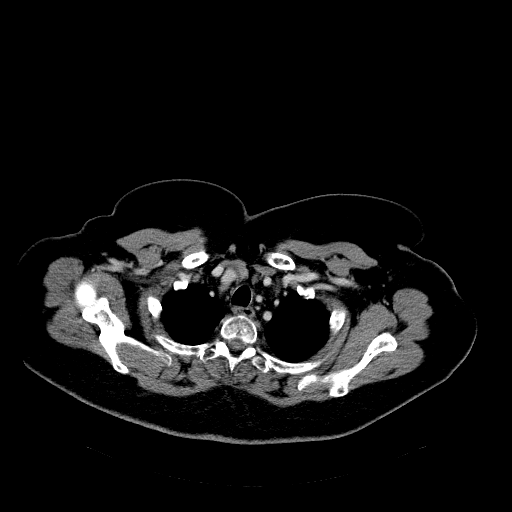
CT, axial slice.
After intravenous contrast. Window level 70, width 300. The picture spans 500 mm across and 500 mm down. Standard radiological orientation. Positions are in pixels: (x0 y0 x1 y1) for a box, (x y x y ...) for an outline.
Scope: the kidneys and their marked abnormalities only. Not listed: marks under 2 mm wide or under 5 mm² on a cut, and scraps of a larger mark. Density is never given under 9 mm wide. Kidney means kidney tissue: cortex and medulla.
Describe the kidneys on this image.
This slice is roughly 23 cm above the level of the kidneys and shows no kidney.